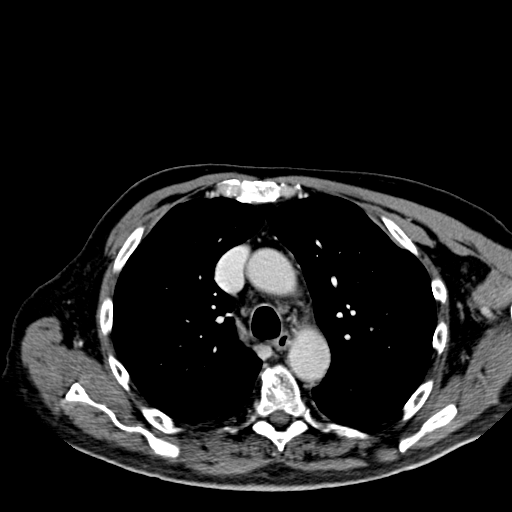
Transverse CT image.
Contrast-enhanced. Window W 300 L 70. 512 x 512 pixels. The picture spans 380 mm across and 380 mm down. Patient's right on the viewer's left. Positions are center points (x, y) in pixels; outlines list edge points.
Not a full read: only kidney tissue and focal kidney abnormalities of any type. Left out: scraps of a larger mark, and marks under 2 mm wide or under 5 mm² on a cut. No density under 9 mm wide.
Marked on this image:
The slice lies above the level of the kidney, by about 19 cm; no kidney tissue is cut.